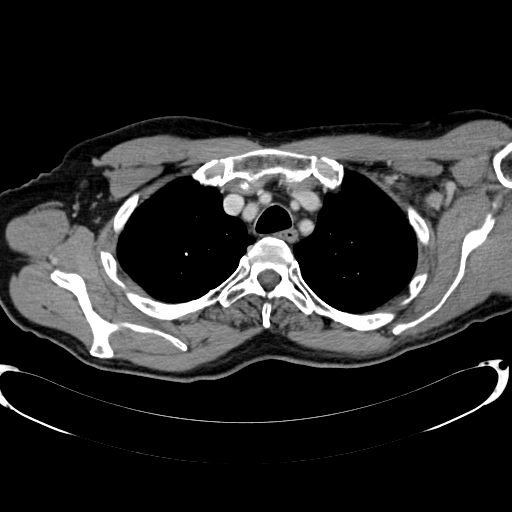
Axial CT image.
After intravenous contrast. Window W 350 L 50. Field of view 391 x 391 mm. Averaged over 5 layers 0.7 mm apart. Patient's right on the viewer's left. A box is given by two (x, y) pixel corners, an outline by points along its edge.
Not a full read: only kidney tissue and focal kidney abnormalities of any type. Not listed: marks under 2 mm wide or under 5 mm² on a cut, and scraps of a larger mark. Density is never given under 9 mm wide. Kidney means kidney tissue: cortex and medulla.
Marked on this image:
No kidney is on this slice, which lies about 24 cm above the level of the kidneys.